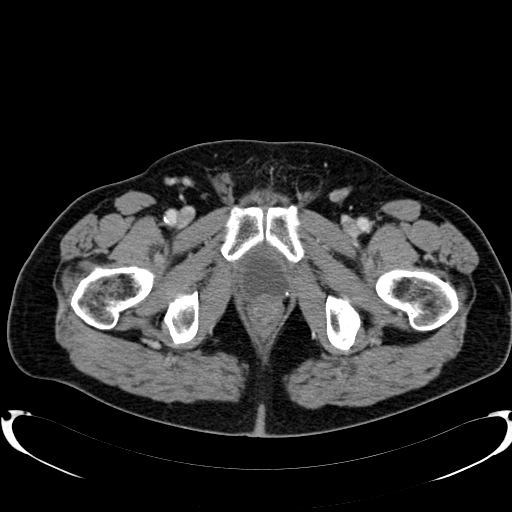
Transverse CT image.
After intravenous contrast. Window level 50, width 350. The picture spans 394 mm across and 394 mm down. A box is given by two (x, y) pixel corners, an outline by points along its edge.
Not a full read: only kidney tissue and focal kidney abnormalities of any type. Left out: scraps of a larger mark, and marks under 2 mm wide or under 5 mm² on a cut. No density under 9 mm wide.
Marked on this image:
No kidney is on this slice, which lies about 20 cm below the level of the kidneys.